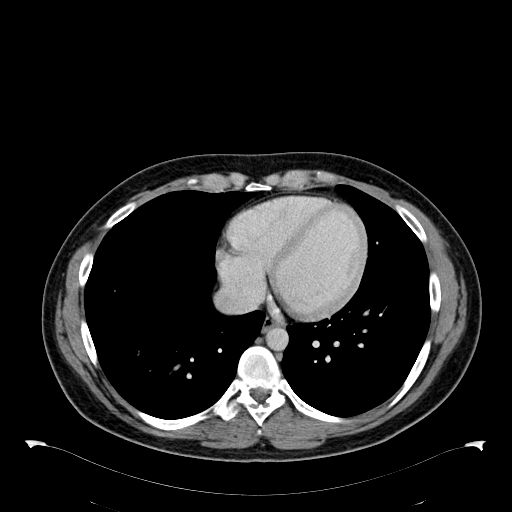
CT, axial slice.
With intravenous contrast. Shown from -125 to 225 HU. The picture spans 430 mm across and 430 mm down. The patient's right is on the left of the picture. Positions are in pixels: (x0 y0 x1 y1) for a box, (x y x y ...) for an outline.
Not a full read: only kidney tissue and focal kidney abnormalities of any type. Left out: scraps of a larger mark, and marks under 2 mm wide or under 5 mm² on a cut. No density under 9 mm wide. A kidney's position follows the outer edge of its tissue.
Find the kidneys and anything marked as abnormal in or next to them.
The slice lies above the level of the kidneys, by roughly 9 cm; no kidney tissue is cut.